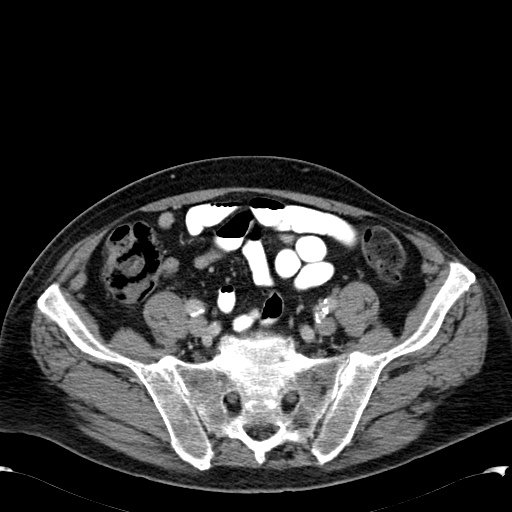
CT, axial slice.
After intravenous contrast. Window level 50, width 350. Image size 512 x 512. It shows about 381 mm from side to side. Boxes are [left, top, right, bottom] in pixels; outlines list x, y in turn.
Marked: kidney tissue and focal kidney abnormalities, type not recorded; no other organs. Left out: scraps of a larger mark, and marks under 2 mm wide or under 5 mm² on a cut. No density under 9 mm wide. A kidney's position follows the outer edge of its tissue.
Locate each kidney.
This slice is about 9 cm below the level of the kidneys and shows no kidney.
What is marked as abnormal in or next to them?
None.